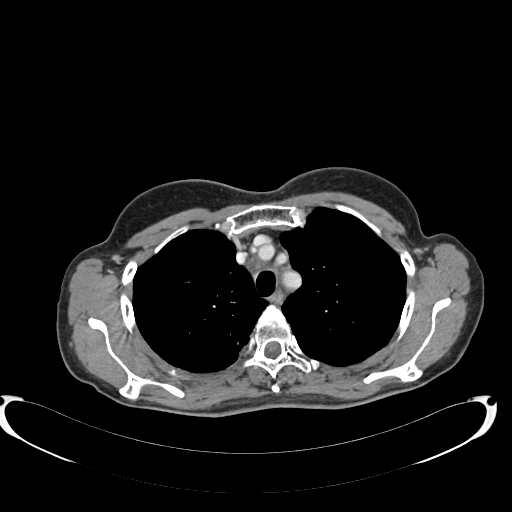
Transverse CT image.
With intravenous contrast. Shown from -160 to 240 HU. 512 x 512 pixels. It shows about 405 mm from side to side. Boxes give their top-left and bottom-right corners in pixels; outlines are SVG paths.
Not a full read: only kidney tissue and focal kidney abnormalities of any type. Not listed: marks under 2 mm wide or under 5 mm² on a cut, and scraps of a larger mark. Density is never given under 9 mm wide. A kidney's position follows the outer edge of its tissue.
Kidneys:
The slice lies above the level of the kidney, by about 21 cm; no kidney tissue is cut.